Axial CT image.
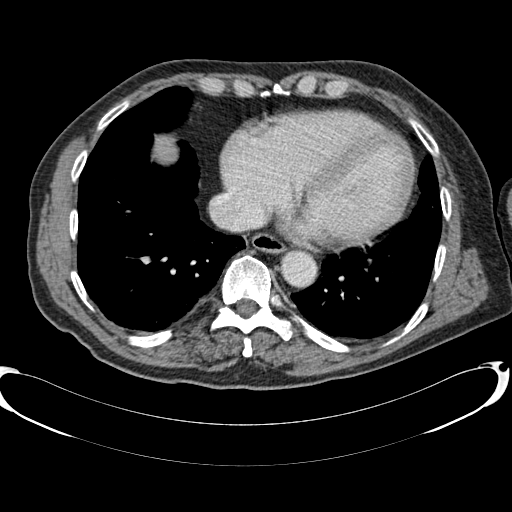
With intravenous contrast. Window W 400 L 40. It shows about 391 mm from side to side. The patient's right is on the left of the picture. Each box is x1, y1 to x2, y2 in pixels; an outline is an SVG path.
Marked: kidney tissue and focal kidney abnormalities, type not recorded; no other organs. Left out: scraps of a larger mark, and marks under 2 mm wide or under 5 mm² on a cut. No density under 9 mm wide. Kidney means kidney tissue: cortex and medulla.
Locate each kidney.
This slice is roughly 8 cm above the level of the kidneys and shows no kidney.
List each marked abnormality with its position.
None.